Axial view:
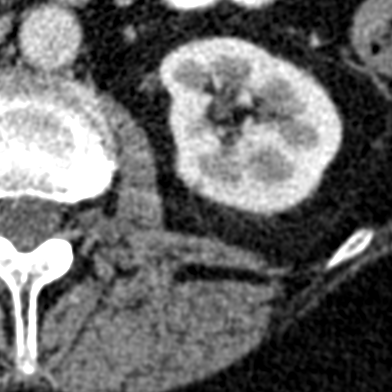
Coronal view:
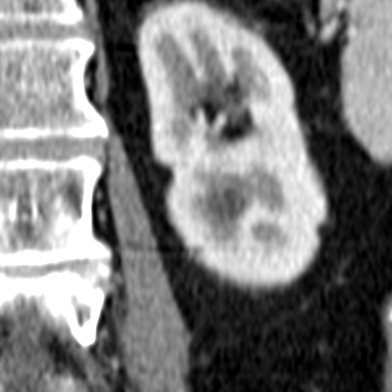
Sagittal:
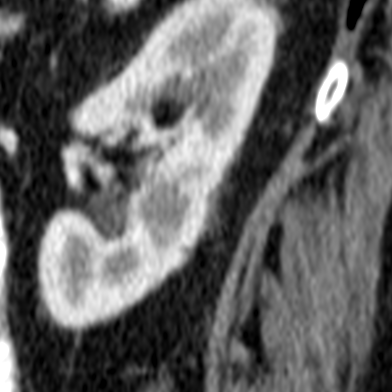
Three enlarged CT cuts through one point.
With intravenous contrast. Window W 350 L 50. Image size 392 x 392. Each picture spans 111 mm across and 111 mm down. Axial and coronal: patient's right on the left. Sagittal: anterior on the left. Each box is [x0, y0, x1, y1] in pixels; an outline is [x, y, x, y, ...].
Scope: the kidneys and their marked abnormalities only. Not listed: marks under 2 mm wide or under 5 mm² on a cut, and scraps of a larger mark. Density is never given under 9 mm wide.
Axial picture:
Left kidney tissue: outline [216, 35, 230, 35, 241, 41, 262, 46, 264, 51, 274, 56, 283, 57, 285, 61, 295, 64, 298, 69, 312, 75, 313, 79, 323, 87, 328, 99, 336, 107, 341, 125, 341, 145, 333, 156, 333, 161, 328, 163, 323, 176, 318, 179, 315, 192, 304, 198, 296, 206, 282, 209, 280, 214, 253, 214, 250, 209, 240, 209, 234, 206, 213, 203, 211, 198, 201, 195, 204, 186, 200, 180, 187, 187, 184, 184, 184, 179, 176, 173, 176, 148, 173, 143, 173, 129, 171, 127, 171, 96, 166, 93, 160, 79, 163, 57, 174, 51, 177, 46, 202, 41].
- Lesion of the left kidney, at [190, 178, 206, 197]; under 5 mm on this cut.
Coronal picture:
Left kidney tissue: outline [163, 0, 203, 0, 212, 7, 222, 9, 227, 14, 240, 20, 248, 28, 256, 30, 263, 37, 268, 47, 275, 52, 292, 83, 295, 111, 303, 129, 306, 153, 324, 191, 325, 219, 318, 230, 317, 245, 311, 261, 306, 265, 304, 271, 291, 282, 282, 285, 247, 285, 231, 281, 208, 268, 201, 260, 203, 255, 202, 249, 199, 247, 189, 249, 173, 223, 169, 203, 171, 173, 163, 165, 154, 150, 150, 96, 144, 82, 139, 53, 142, 21, 148, 11].
- Lesion of the left kidney, at [191, 245, 205, 259]; under 5 mm on this cut.
- Lesion of the left kidney, 14 x 12 mm, at [203, 186, 250, 228].
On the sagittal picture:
Left kidney tissue: outline [185, 0, 266, 0, 276, 10, 278, 29, 275, 55, 267, 74, 264, 89, 259, 95, 253, 118, 246, 128, 241, 147, 231, 160, 220, 182, 204, 229, 194, 246, 182, 249, 185, 260, 176, 270, 156, 285, 151, 293, 140, 297, 135, 304, 114, 316, 106, 317, 91, 326, 59, 326, 45, 308, 41, 294, 39, 259, 41, 243, 47, 225, 58, 210, 77, 209, 82, 210, 88, 218, 95, 221, 104, 232, 121, 231, 127, 218, 128, 200, 142, 179, 147, 166, 146, 155, 140, 149, 134, 131, 129, 131, 125, 135, 82, 137, 74, 132, 74, 116, 85, 99, 100, 84, 110, 81, 114, 74, 143, 47, 161, 22].
Lesion of the left kidney, at [179, 244, 195, 259]; under 5 mm on this cut.
The lesion at [190, 178, 206, 197] (axial), [191, 245, 205, 259] (coronal) and [179, 244, 195, 259] (sagittal) is one and the same: left kidney, posteromedial part, at the junction of the lower pole and mid portion, under 5 mm on the axial cut.